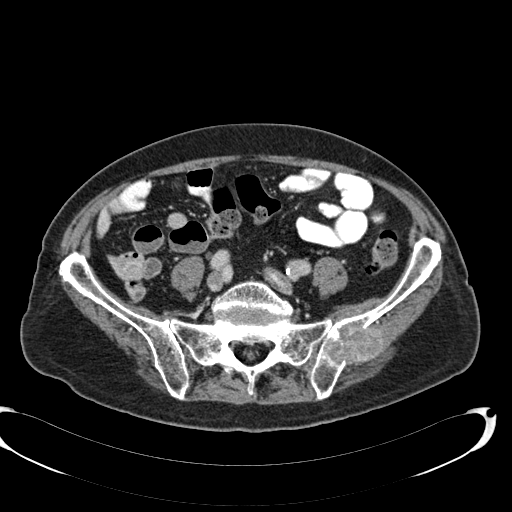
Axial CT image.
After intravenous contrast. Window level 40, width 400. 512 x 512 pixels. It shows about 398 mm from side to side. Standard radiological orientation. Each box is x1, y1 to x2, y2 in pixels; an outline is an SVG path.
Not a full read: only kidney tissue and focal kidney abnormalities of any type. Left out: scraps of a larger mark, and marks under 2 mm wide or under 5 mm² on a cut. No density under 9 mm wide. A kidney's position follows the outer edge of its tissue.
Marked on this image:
No kidney is on this slice, which lies about 8 cm below the level of the kidneys.